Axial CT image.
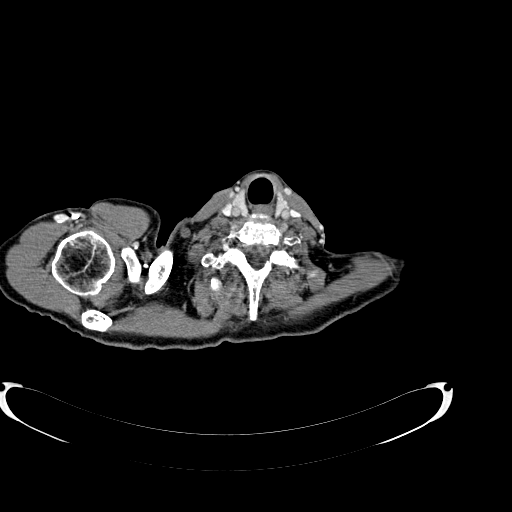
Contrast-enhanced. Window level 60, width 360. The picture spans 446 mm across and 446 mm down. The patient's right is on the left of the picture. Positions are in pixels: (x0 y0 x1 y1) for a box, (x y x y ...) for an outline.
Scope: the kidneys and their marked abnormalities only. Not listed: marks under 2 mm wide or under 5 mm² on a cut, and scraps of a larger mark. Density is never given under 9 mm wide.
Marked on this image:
No kidney is on this slice, which lies roughly 31 cm above the level of the kidneys.